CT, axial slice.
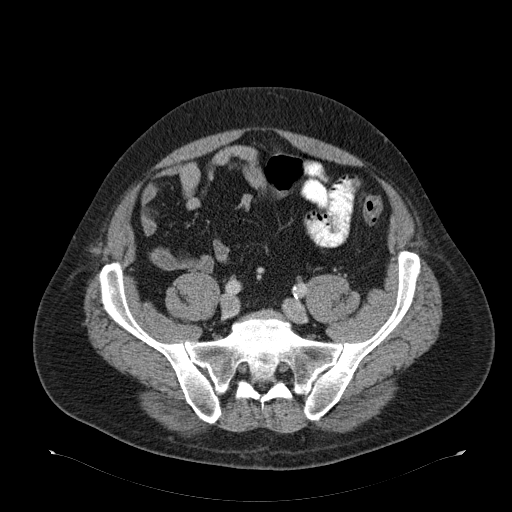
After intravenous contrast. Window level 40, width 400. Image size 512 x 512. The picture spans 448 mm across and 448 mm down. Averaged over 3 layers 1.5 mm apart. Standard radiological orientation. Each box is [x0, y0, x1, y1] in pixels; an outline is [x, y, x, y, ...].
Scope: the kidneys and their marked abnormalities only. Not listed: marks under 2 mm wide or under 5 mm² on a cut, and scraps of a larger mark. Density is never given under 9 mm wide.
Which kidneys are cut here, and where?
The slice lies below the level of the kidneys, by about 10 cm; no kidney tissue is cut.
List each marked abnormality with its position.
None.